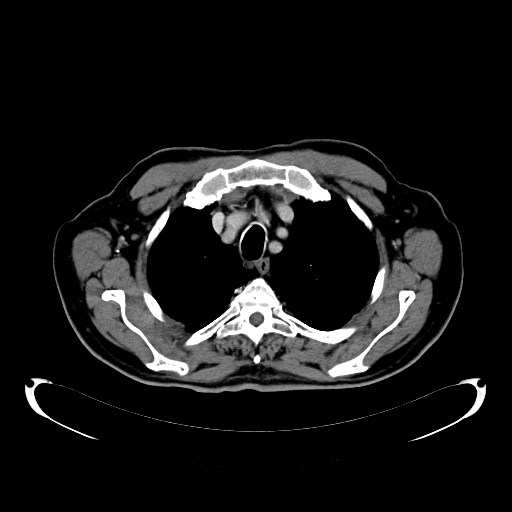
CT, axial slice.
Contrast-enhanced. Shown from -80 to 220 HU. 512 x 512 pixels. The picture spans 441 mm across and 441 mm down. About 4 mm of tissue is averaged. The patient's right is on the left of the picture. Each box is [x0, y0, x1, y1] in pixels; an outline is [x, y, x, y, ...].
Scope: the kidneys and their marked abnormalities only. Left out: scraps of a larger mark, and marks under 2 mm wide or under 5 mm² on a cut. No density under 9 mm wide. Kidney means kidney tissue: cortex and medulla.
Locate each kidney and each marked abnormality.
No kidney is on this slice, which lies about 23 cm above the level of the kidneys.